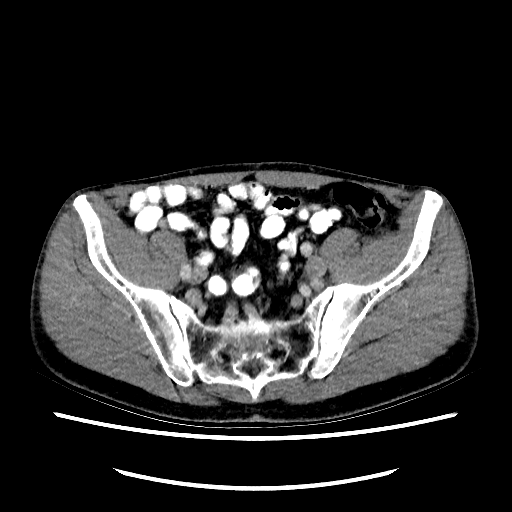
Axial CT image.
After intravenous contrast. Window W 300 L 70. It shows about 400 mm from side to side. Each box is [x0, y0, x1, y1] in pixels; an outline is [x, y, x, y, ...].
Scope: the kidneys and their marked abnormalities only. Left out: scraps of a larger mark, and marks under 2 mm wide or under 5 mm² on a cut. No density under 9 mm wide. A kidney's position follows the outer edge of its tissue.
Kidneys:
This slice is roughly 12 cm below the level of the kidneys and shows no kidney.